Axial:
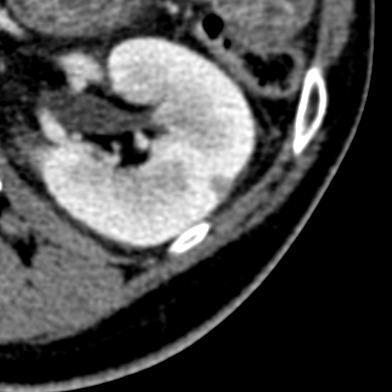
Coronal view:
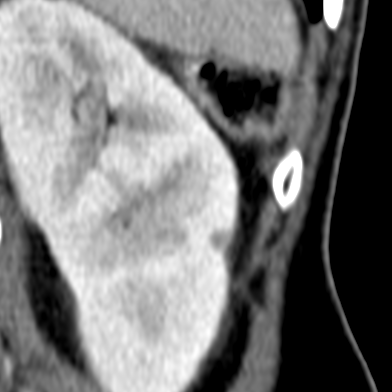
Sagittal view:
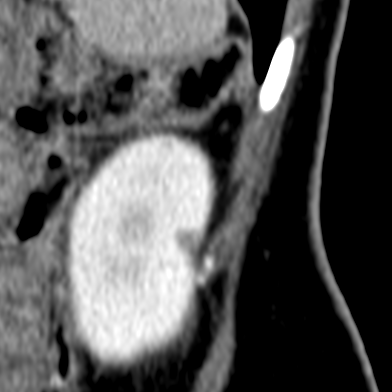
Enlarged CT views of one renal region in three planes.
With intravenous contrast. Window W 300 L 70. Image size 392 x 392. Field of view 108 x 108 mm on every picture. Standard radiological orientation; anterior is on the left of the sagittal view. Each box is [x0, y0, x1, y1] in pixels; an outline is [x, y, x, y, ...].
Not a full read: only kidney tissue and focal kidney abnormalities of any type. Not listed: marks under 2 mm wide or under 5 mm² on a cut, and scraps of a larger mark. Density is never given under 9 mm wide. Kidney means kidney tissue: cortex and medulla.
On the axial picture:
Left kidney [31, 35, 260, 250], cut through its middle third.
[{"finding": "abnormality", "kidney": "left", "site": "posterolateral part", "size": "0.8 x 0.7 cm", "location": "[206, 172, 238, 202]"}]
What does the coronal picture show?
Left kidney tissue: [0, 0, 240, 391].
[{"finding": "abnormality", "kidney": "left", "site": "lateral part", "size": "0.7 x 0.6 cm", "location": "[206, 226, 237, 253]"}]
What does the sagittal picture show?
Left kidney tissue: [64, 133, 213, 367].
[{"finding": "abnormality", "kidney": "left", "site": "posterior part", "size": "0.7 x 0.6 cm", "location": "[173, 226, 201, 252]"}]
The abnormality at [206, 172, 238, 202] (axial), [206, 226, 237, 253] (coronal) and [173, 226, 201, 252] (sagittal) is one and the same: left kidney, posterolateral part, at the junction of the lower third and middle third, transverse 8 mm, AP 7 mm, craniocaudal 6 mm.